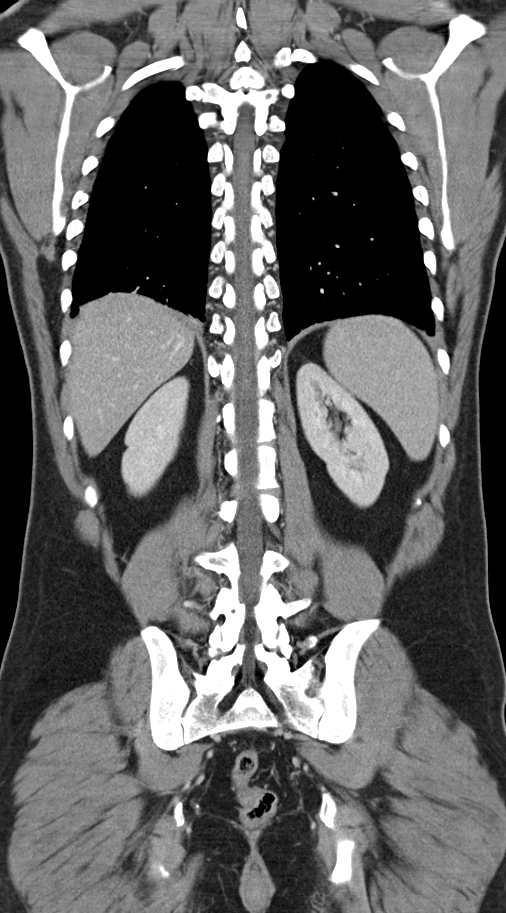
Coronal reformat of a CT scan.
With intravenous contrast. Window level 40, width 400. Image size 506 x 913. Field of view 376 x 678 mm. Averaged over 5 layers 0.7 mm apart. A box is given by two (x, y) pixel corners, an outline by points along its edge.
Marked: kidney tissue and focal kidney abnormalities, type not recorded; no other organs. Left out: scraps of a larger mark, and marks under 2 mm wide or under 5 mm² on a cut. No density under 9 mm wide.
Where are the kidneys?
Right kidney tissue: outline (176, 380) (182, 380) (186, 382) (188, 386) (188, 393) (184, 410) (183, 423) (174, 454) (155, 483) (146, 491) (136, 492) (128, 483) (122, 472) (123, 458) (129, 447) (128, 444) (125, 441) (125, 436) (128, 433) (135, 417) (143, 406) (164, 386). Left kidney tissue: outline (307, 363) (314, 363) (325, 371) (353, 398) (370, 418) (380, 435) (383, 446) (388, 456) (389, 468) (385, 477) (385, 483) (376, 500) (369, 505) (358, 505) (352, 502) (331, 477) (325, 462) (317, 454) (307, 439) (301, 421) (297, 396) (297, 375) (302, 366).
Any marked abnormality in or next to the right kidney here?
No. No focal abnormality is marked in the right kidney on this image.
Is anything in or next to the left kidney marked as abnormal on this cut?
None to list on this cut.